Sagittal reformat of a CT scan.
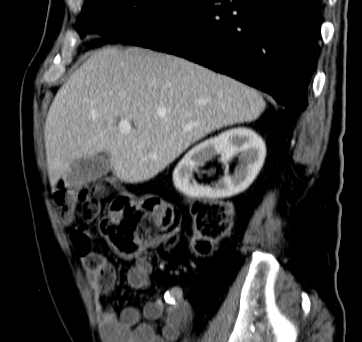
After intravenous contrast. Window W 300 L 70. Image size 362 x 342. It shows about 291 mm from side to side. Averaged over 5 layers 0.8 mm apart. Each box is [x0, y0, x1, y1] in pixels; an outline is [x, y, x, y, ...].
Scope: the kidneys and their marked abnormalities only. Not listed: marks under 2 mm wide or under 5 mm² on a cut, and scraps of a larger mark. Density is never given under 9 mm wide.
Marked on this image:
Right kidney [170, 125, 268, 201].